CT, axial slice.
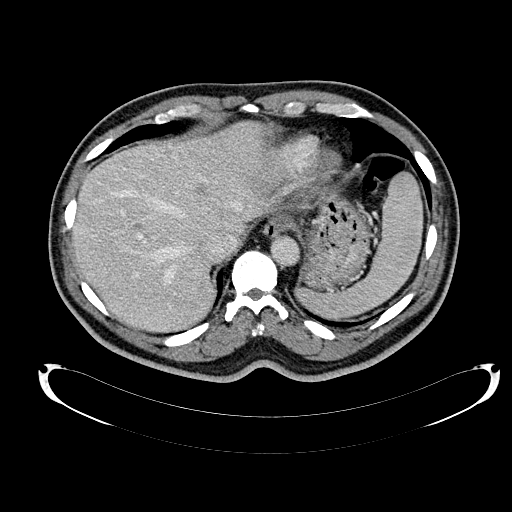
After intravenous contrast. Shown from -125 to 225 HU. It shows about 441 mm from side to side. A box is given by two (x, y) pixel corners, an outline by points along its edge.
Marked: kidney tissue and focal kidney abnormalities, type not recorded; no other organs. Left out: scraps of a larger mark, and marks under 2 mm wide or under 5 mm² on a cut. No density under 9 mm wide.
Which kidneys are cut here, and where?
No kidney is on this slice, which lies about 3 cm above the level of the kidneys.
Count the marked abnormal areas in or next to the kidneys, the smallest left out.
None.